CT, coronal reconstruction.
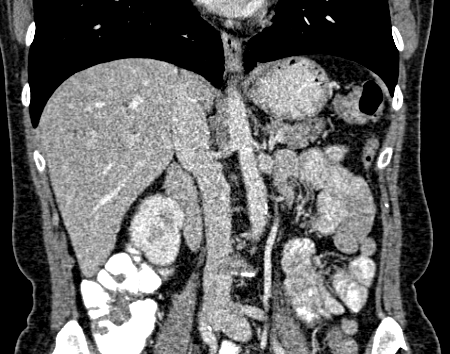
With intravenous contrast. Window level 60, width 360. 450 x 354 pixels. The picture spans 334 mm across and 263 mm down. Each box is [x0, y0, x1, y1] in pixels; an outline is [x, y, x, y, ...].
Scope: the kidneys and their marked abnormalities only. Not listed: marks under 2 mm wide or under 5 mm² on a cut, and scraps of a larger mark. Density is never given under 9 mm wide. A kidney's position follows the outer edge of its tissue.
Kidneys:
The right renal parenchyma is at [130, 195, 185, 264]. The left kidney is not seen on this cut.
No focal abnormality is recorded in the right kidney on this cut.